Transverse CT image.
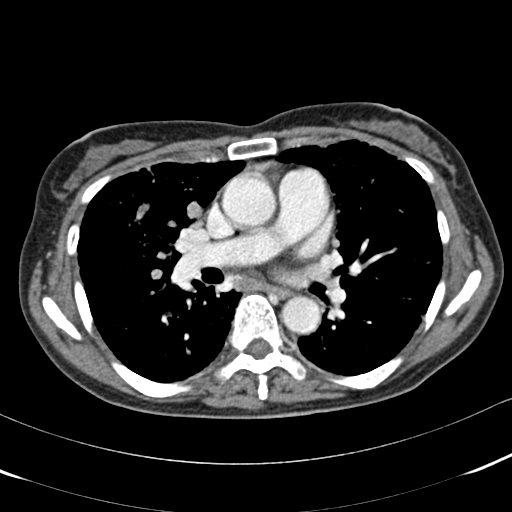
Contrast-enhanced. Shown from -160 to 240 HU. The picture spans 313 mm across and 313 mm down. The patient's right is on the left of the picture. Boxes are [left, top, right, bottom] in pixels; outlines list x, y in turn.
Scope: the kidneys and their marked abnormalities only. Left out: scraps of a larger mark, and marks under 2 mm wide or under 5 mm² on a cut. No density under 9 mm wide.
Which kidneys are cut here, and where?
This slice is about 11 cm above the level of the kidneys and shows no kidney.
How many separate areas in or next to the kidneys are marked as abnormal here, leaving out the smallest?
None.